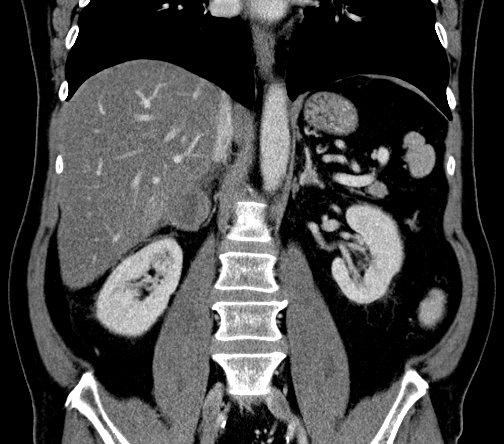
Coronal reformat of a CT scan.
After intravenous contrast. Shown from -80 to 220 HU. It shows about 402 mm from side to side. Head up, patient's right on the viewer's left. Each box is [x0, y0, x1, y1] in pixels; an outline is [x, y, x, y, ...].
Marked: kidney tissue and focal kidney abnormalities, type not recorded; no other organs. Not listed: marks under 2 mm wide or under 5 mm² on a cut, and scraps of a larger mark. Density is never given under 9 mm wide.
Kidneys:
Right kidney [95, 235, 185, 338]. Left kidney [330, 203, 405, 306].
No focal lesion is recorded in either kidney on this cut.